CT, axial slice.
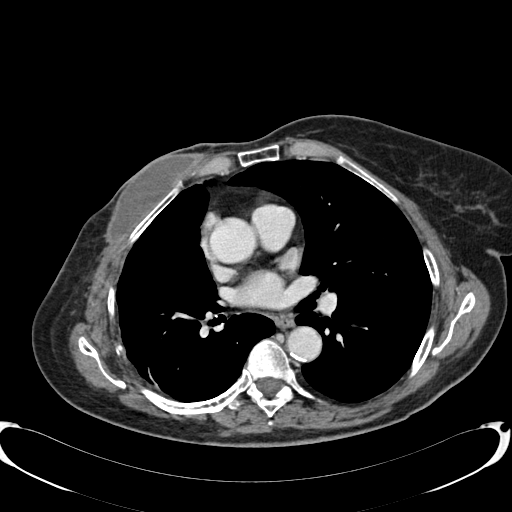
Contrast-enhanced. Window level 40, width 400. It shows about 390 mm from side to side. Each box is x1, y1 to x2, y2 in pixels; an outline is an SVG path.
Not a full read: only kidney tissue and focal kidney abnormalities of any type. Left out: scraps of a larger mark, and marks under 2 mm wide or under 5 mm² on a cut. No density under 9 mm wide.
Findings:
The slice lies above the level of the kidney, by about 15 cm; no kidney tissue is cut.